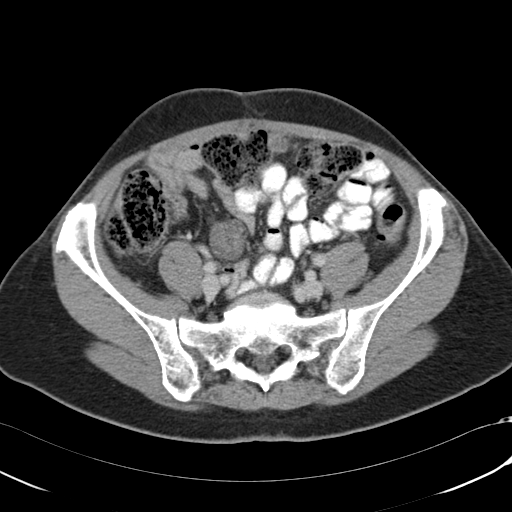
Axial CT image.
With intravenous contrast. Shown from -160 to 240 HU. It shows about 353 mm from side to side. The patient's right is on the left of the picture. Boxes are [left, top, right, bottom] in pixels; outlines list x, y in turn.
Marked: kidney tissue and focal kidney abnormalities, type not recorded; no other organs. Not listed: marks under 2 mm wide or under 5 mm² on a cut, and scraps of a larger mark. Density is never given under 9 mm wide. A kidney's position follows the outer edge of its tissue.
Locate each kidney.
The slice lies below the level of the kidneys, by about 6 cm; no kidney tissue is cut.
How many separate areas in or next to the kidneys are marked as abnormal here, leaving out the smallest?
None.